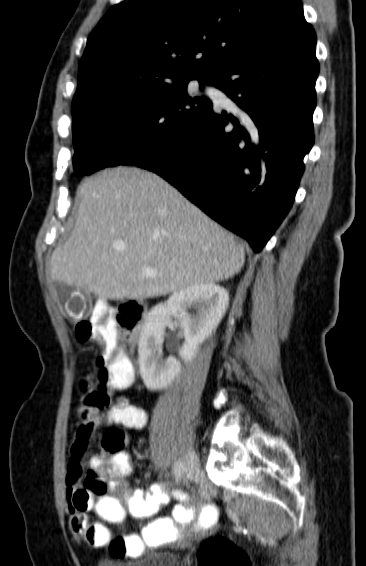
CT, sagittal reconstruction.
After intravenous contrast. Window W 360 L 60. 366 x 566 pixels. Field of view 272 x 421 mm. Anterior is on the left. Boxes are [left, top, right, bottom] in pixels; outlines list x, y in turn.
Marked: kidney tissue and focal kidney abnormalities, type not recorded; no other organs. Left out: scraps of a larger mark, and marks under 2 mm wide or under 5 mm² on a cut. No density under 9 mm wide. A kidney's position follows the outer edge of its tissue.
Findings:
The right renal parenchyma is at [137, 282, 230, 392].
The right kidney shows no marked focal abnormality here.